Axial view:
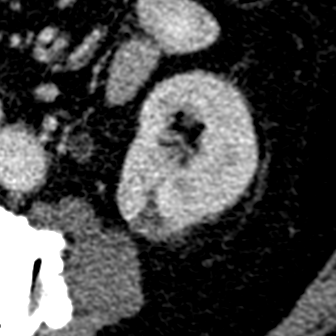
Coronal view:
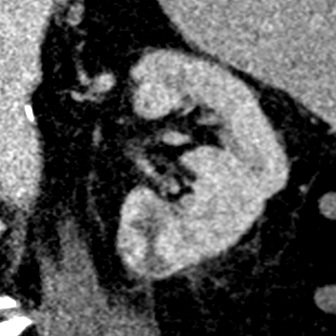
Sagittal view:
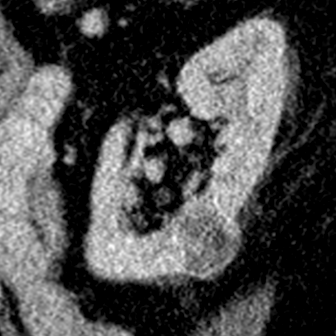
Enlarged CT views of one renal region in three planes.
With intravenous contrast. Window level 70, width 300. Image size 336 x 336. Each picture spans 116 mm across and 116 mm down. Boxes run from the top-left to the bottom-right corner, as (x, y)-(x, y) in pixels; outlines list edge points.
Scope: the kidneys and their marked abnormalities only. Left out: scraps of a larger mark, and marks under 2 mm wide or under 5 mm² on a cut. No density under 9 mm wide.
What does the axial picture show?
Left kidney tissue: outline (184, 73) (209, 73) (232, 85) (248, 104) (254, 134) (257, 139) (257, 167) (242, 194) (219, 214) (209, 217) (191, 226) (188, 224) (188, 216) (195, 211) (194, 194) (188, 187) (188, 180) (185, 177) (176, 169) (156, 161) (134, 164) (130, 168) (126, 166) (128, 155) (139, 132) (140, 113) (143, 110) (149, 93) (153, 91) (160, 82); the slice crosses its lower pole.
Lesion of the left kidney, posteromedial part, 30 x 26 mm, outline (143, 161) (158, 161) (172, 166) (188, 179) (188, 186) (194, 193) (195, 213) (188, 217) (188, 228) (183, 236) (165, 241) (150, 240) (134, 232) (120, 212) (117, 202) (117, 186) (122, 179) (123, 174) (130, 166); mean about 105 HU.
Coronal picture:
Left kidney tissue: outline (157, 50) (181, 51) (190, 56) (209, 60) (239, 79) (249, 88) (254, 97) (258, 100) (272, 132) (285, 152) (288, 162) (288, 177) (286, 183) (268, 201) (261, 216) (250, 229) (224, 251) (189, 266) (186, 266) (187, 259) (194, 255) (193, 228) (190, 222) (183, 220) (171, 209) (163, 206) (147, 207) (141, 209) (125, 222) (120, 221) (122, 204) (127, 198) (130, 190) (137, 186) (149, 188) (175, 206) (181, 206) (193, 193) (195, 184) (194, 174) (185, 163) (186, 156) (197, 147) (203, 145) (220, 147) (223, 145) (224, 141) (223, 131) (219, 122) (209, 116) (207, 112) (199, 106) (192, 106) (187, 109) (170, 111) (155, 119) (144, 117) (138, 112) (136, 104) (136, 67) (138, 62) (149, 52).
- Lesion of the left kidney, medial part, 28 x 26 mm, outline (151, 206) (168, 207) (178, 213) (183, 219) (190, 221) (193, 226) (194, 256) (191, 257) (174, 276) (166, 279) (144, 279) (132, 276) (122, 264) (117, 253) (117, 238) (121, 224) (140, 209).
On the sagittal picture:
Left kidney tissue: in two parts, outline (123, 121) (128, 126) (128, 133) (125, 143) (125, 157) (120, 172) (119, 194) (117, 198) (117, 222) (129, 235) (144, 236) (162, 230) (163, 234) (160, 239) (170, 247) (165, 260) (173, 266) (173, 275) (162, 275) (148, 281) (104, 278) (93, 273) (86, 260) (86, 244) (90, 235) (90, 225) (93, 215) (91, 201) (93, 183) (100, 164) (103, 144) (114, 126) and outline (259, 15) (276, 18) (284, 27) (287, 39) (289, 80) (287, 86) (287, 98) (269, 160) (251, 192) (247, 216) (243, 224) (239, 224) (211, 208) (184, 205) (185, 200) (202, 192) (212, 176) (212, 167) (220, 148) (217, 130) (220, 122) (217, 120) (196, 117) (188, 109) (178, 92) (177, 85) (187, 60) (196, 52) (202, 49) (206, 44) (222, 36) (243, 20).
- 29 x 27 mm lesion of the left kidney, posterior part, outline (185, 206) (213, 208) (239, 223) (241, 226) (241, 243) (235, 258) (219, 276) (214, 279) (181, 277) (175, 273) (172, 266) (165, 261) (170, 248) (161, 242) (160, 237) (175, 214).
Axial (115, 159)-(197, 243), coronal (115, 204)-(196, 281) and sagittal (158, 204)-(243, 281) show the same lesion: left kidney, posteromedial part, at the junction of the lower pole and interpolar region, 27 x 28 x 25 mm (transverse x AP x craniocaudal).